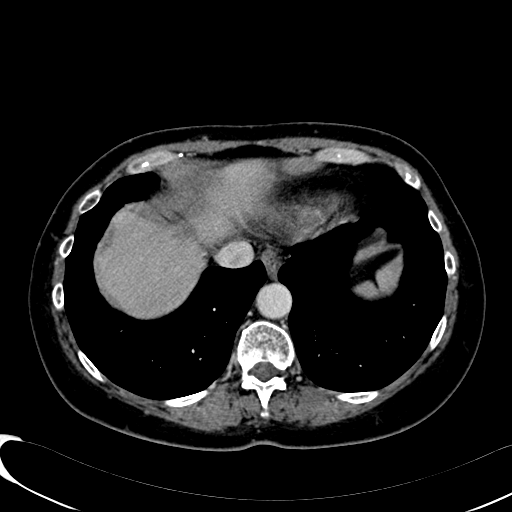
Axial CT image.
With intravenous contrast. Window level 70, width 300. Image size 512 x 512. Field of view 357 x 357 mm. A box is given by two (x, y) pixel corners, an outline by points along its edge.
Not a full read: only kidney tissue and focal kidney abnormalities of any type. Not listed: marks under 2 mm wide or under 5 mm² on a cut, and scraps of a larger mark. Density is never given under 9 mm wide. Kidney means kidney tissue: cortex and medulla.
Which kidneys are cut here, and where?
The slice lies above the level of the kidneys, by about 4 cm; no kidney tissue is cut.
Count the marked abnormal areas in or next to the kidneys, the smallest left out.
None.